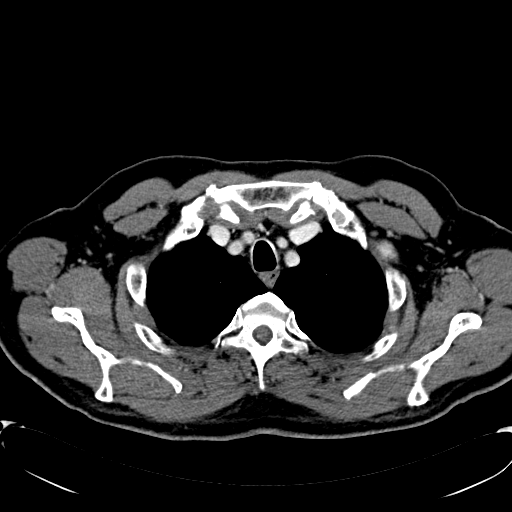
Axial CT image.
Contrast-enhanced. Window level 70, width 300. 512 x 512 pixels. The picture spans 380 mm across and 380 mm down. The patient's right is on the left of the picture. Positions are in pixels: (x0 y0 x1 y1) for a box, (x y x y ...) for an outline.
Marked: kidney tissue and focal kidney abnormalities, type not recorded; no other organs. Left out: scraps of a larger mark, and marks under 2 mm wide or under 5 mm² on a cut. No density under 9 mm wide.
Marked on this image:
This slice is about 23 cm above the level of the kidney and shows no kidney.